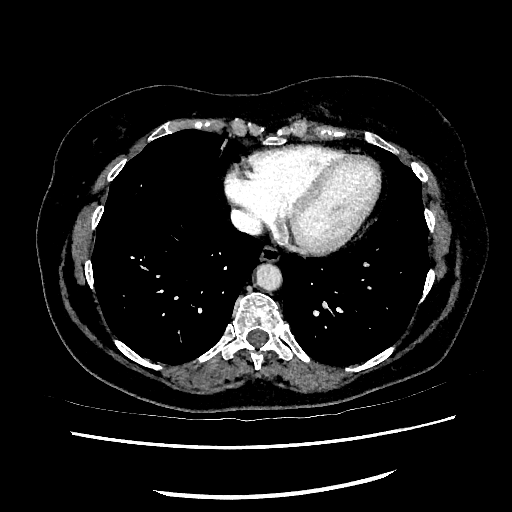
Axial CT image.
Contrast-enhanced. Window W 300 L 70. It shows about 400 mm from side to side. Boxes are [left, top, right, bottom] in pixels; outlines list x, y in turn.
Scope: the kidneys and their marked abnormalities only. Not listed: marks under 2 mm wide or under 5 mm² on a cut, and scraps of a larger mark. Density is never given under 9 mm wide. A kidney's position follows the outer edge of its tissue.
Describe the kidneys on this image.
The slice lies above the level of the kidneys, by about 6 cm; no kidney tissue is cut.